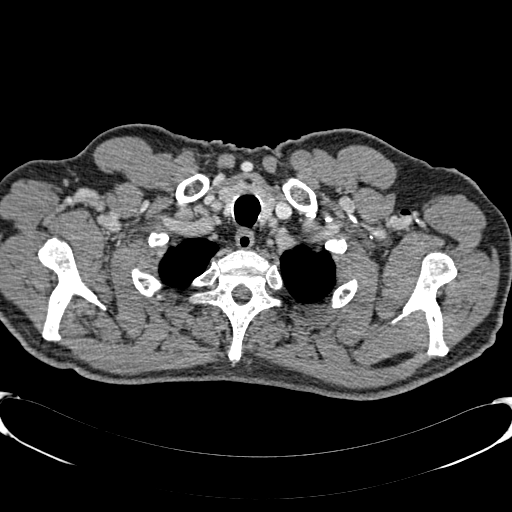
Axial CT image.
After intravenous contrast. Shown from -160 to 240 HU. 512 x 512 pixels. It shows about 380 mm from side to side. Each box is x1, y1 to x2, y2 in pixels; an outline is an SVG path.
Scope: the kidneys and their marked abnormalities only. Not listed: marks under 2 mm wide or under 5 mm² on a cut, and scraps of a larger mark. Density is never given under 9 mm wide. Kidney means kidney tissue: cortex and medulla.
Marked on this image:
The slice lies above the level of the kidneys, by about 27 cm; no kidney tissue is cut.